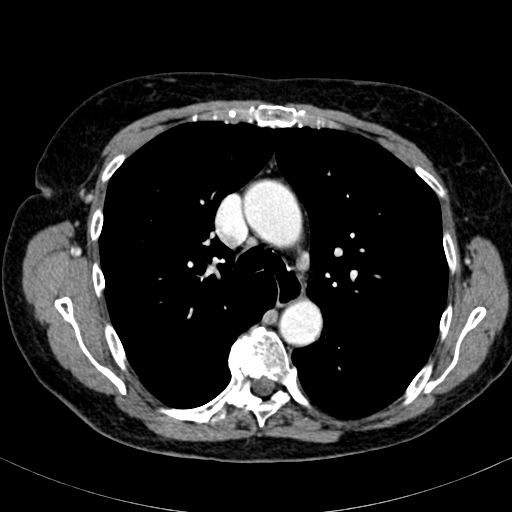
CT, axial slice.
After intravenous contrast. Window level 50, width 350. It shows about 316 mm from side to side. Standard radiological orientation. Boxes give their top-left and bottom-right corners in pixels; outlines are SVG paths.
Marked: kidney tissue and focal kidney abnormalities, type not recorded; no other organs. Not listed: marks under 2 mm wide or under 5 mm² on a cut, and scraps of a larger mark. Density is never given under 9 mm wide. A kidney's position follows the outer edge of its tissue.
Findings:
No kidney is on this slice, which lies roughly 11 cm above the level of the kidneys.